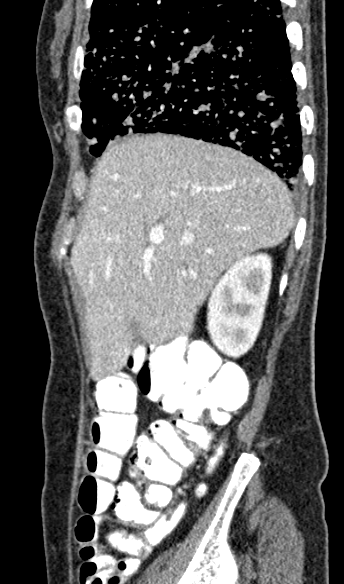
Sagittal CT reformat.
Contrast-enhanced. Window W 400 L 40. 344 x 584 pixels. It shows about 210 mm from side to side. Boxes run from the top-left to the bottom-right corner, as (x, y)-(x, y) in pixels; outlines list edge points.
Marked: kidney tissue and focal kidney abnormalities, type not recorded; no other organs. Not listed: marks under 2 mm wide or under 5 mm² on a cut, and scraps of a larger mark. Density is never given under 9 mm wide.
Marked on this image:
Right kidney (207, 253)-(273, 359).
The right kidney shows no marked lesion here.